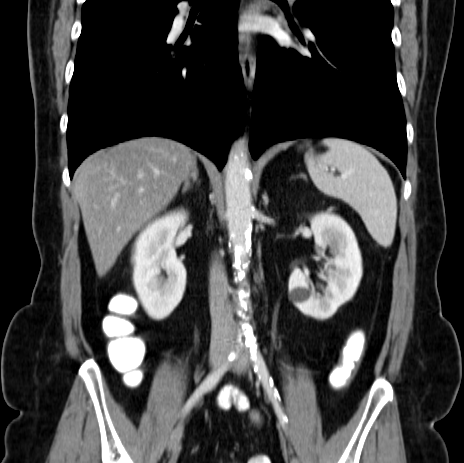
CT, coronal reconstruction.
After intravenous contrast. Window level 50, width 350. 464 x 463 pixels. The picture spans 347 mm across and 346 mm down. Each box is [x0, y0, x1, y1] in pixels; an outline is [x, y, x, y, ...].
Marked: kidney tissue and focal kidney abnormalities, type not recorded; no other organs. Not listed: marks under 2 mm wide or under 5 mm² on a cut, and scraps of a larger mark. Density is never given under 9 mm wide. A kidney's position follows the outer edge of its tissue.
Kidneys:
Right kidney [131, 209, 190, 321]. Left kidney tissue: in two parts, outline [294, 269, 301, 269, 304, 272, 307, 279, 308, 285, 311, 291, 308, 291, 303, 287, 296, 287, 289, 291, 289, 279, 292, 274, 292, 271] and outline [324, 213, 334, 213, 341, 216, 352, 229, 357, 239, 360, 250, 363, 271, 362, 280, 353, 298, 345, 303, 329, 319, 319, 321, 311, 317, 306, 317, 296, 307, 295, 303, 302, 303, 306, 301, 310, 297, 312, 291, 317, 296, 321, 297, 331, 277, 331, 276, 325, 272, 325, 265, 333, 257, 331, 251, 328, 247, 324, 247, 324, 254, 321, 256, 317, 251, 315, 239, 310, 230, 312, 217, 317, 214].
[{"finding": "lesion", "kidney": "left", "site": "medial lower pole", "size": "17 x 13 mm", "density": "about 15 HU inside, near water density", "location": "[287, 286, 312, 304]"}]
No lesion is recorded in the right kidney on this cut.